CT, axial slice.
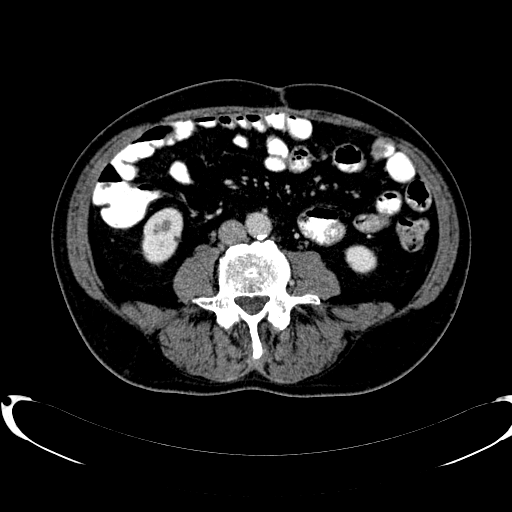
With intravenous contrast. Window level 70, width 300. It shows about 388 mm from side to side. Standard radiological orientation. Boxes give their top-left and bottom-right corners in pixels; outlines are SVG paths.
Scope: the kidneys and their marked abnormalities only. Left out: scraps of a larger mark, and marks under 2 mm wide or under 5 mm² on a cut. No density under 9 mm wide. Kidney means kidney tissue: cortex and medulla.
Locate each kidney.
Right kidney tissue: outline M166 207L176 208L181 212L183 218V230L181 238L177 236L174 238L178 241L177 249L174 255L165 263L156 265L149 263L145 259L143 248L144 228L145 224L156 212L163 210Z, cut through its lower pole. Left kidney tissue: outline M356 244L364 245L365 247H367L369 249H371L373 252H375L377 257V267L375 271L371 273L362 274L355 272L348 265L346 261V256L344 255V252L346 251V249L348 247H350L351 245Z, at the level of its lower pole.
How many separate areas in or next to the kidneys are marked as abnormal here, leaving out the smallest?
One.
Right renal focal lesion, at x1=173 y1=235 x2=180 y2=242; under 5 mm on this cut.
No focal lesion is recorded in the left kidney on this cut.